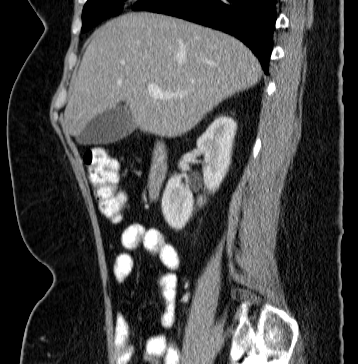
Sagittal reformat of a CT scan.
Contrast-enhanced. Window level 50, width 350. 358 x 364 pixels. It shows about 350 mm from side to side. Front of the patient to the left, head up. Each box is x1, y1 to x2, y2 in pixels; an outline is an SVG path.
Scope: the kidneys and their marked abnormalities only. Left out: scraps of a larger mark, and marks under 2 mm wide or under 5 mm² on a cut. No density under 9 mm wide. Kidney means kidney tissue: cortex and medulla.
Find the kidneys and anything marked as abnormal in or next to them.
Right kidney tissue: in two parts, outline M173 176L180 178L181 181L188 186L192 193L193 200V207L188 221L181 228H175L169 224L164 214L162 206V199L164 197L165 188L169 180Z and outline M222 116L229 117L233 120L236 126L231 142L230 159L228 161L226 172L219 186L215 189H209L206 184L204 171L208 165V161L205 159L206 157L204 154L198 152L197 142L199 138L210 128L214 121Z.
No abnormality is recorded in the right kidney on this cut.